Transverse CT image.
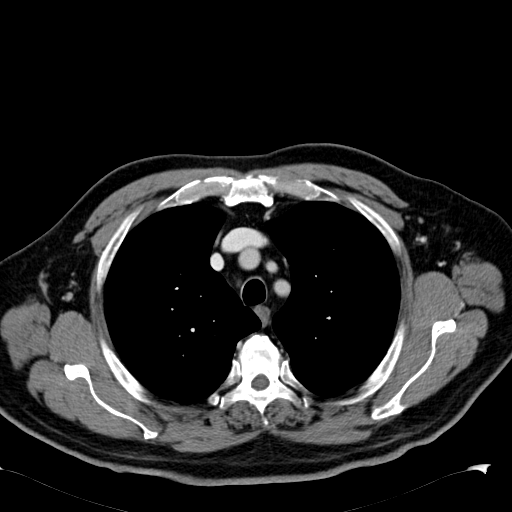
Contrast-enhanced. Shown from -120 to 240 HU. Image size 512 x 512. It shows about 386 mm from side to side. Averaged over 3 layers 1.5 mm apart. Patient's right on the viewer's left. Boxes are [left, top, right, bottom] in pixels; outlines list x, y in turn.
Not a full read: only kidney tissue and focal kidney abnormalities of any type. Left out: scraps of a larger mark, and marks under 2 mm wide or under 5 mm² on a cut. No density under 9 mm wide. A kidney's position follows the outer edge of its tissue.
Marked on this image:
No kidney is on this slice, which lies roughly 25 cm above the level of the kidney.